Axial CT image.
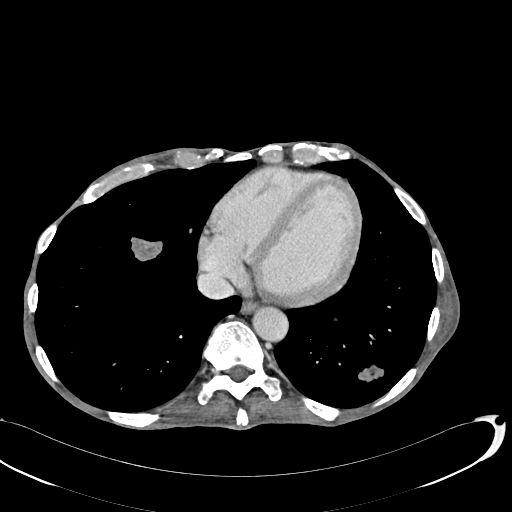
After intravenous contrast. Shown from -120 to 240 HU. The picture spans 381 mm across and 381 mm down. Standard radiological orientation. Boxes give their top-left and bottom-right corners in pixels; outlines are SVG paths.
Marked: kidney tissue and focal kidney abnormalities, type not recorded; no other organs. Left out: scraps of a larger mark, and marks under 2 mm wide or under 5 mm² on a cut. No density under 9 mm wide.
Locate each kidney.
This slice is roughly 12 cm above the level of the kidney and shows no kidney.
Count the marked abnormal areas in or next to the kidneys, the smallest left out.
None.